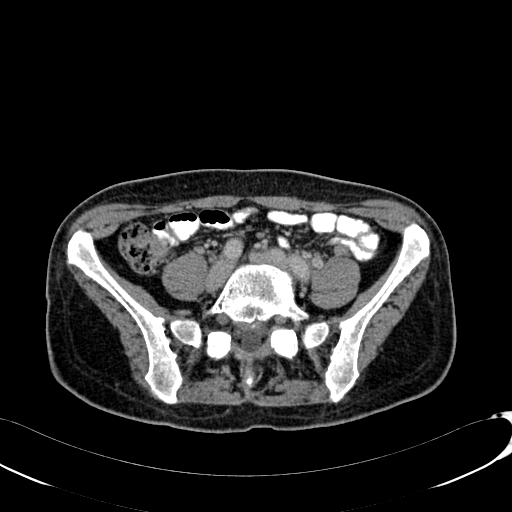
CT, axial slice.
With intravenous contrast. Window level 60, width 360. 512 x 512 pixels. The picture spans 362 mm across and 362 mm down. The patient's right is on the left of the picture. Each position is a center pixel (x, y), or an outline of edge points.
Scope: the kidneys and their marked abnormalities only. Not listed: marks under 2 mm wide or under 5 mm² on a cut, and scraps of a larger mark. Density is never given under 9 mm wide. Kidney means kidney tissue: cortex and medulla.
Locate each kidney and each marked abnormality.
No kidney is on this slice, which lies about 7 cm below the level of the kidneys.